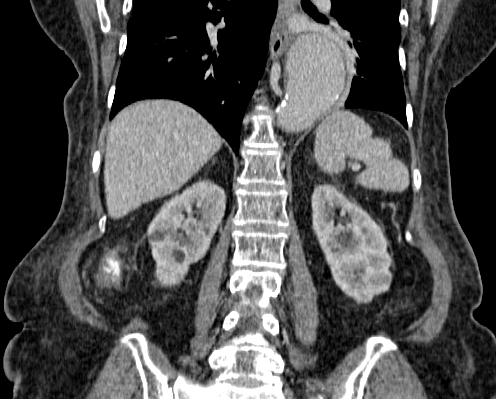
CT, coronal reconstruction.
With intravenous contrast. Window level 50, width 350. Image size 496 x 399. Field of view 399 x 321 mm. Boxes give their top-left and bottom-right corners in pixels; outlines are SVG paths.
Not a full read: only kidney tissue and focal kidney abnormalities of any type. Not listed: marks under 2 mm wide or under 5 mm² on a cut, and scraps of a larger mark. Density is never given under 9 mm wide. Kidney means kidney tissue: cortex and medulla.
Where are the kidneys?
Right kidney tissue: outline M199 181H207L209 183L213 181L220 186L225 194V212L222 217L220 226L215 232L207 247L203 259L196 265H192L189 268L190 272L186 275L183 283L178 287H172L169 289L160 285L157 280V277L155 275L154 256L149 243L159 242L164 239L165 236L160 229H157L150 235H147L148 229L152 220L165 203L174 196H177L180 192H183L186 188Z. Left kidney tissue: x1=310 y1=183 x2=395 y2=306.
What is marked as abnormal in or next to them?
- 13 x 11 mm abnormality of the right kidney, lateral middle third, at x1=148 y1=228 x2=166 y2=243; attenuation near 10 HU, close to water in density.
- The right kidney has an abnormality of 12 x 10 mm, at x1=172 y1=249 x2=187 y2=264; about -15 HU inside, hypodense to the adjacent parenchyma (95 HU).
- Abnormality of the right kidney, medial part, 8 x 7 mm, at x1=201 y1=226 x2=213 y2=236.
- Abnormality of the right kidney, at x1=202 y1=176 x2=211 y2=184; only its edge is cut here.
- The left kidney has an abnormality of 6 x 4 mm, medial middle third, at x1=330 y1=247 x2=339 y2=254.
- Abnormality of the left kidney, lateral middle third, 5 x 4 mm, at x1=360 y1=226 x2=368 y2=234.